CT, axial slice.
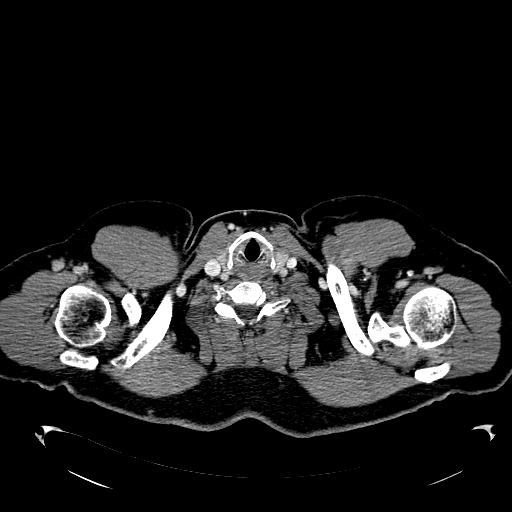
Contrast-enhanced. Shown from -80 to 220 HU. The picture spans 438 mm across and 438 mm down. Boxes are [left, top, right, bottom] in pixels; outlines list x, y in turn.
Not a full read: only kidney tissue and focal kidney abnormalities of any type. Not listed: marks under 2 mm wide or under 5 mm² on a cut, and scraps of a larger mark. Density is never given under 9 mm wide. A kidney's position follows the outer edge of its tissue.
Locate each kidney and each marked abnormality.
No kidney is on this slice, which lies about 30 cm above the level of the kidneys.